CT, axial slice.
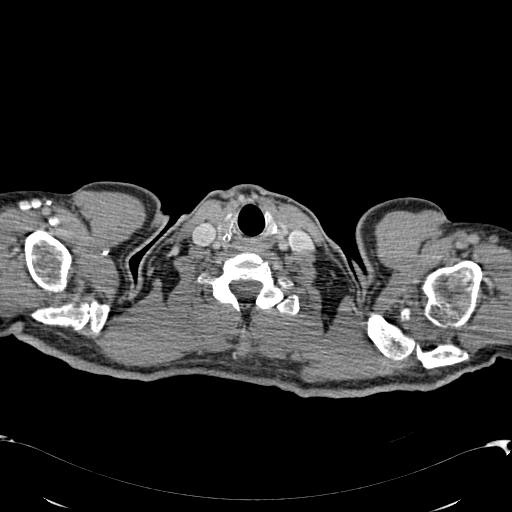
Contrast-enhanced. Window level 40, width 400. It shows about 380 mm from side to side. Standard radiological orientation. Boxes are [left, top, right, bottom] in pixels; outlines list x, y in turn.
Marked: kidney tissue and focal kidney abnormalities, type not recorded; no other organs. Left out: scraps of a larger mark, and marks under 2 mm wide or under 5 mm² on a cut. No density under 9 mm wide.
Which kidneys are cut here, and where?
No kidney is on this slice, which lies about 27 cm above the level of the kidneys.
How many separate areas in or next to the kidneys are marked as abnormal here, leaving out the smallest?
None.